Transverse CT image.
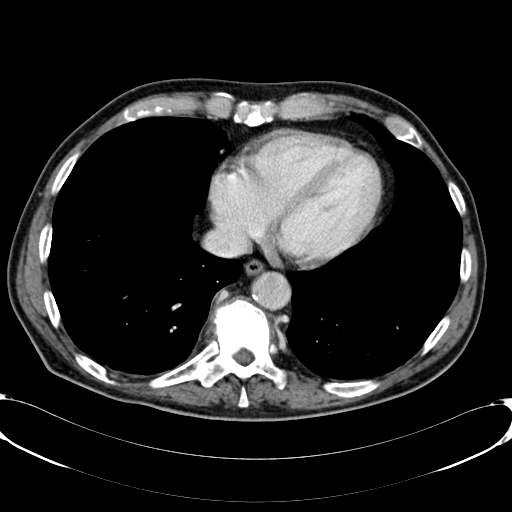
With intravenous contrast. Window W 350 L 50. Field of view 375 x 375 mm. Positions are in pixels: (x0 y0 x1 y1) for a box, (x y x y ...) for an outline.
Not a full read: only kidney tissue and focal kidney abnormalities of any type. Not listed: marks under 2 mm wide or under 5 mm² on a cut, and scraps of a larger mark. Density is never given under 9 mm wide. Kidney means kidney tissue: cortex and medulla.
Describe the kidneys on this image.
This slice is about 8 cm above the level of the kidneys and shows no kidney.